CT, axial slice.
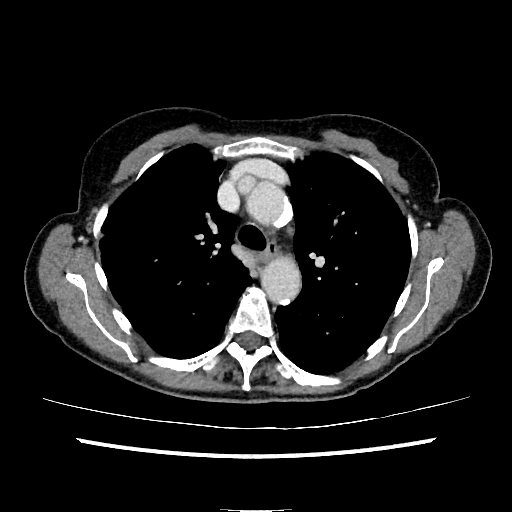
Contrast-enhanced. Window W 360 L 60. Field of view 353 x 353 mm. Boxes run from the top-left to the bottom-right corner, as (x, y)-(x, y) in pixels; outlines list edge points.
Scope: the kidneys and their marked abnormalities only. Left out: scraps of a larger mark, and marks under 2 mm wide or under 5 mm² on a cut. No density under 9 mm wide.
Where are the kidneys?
The slice lies above the level of the kidneys, by roughly 18 cm; no kidney tissue is cut.
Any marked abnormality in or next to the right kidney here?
No.
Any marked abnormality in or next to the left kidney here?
No.